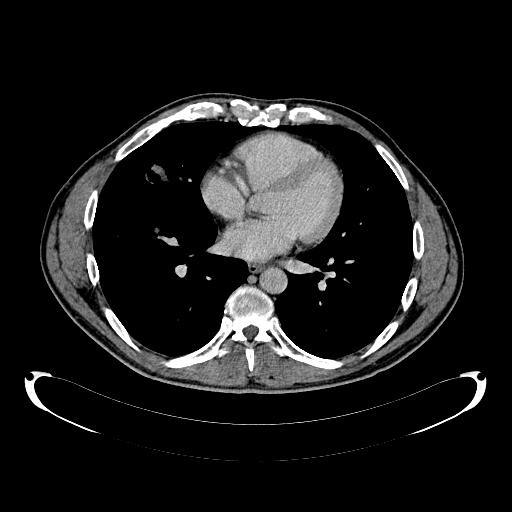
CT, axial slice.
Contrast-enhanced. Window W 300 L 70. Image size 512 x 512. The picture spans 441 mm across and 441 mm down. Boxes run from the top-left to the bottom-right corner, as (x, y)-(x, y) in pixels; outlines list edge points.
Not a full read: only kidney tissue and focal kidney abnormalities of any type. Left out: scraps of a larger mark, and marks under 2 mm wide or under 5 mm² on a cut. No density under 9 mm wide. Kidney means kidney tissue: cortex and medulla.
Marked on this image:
This slice is about 12 cm above the level of the kidneys and shows no kidney.